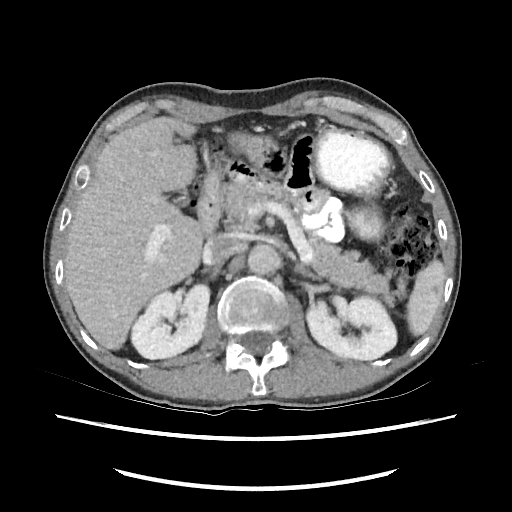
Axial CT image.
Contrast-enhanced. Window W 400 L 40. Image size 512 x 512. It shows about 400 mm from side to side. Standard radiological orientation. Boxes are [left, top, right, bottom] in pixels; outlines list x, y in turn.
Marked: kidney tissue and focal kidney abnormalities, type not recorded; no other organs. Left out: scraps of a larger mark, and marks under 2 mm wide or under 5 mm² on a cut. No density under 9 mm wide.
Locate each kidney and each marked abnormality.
Right kidney [131, 284, 212, 361]. The left renal parenchyma is at [306, 296, 399, 362], cut through its middle third.
No focal abnormality is marked in either kidney on this image.